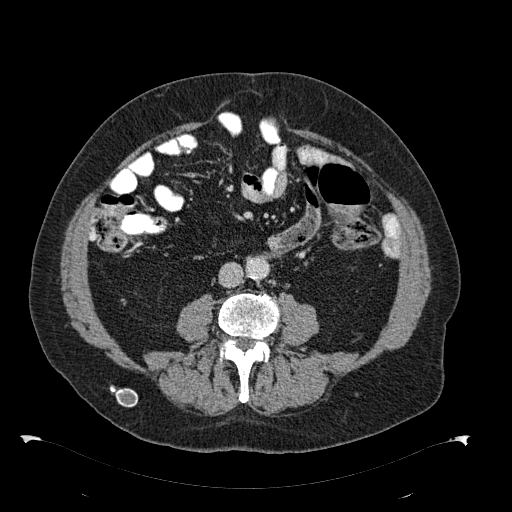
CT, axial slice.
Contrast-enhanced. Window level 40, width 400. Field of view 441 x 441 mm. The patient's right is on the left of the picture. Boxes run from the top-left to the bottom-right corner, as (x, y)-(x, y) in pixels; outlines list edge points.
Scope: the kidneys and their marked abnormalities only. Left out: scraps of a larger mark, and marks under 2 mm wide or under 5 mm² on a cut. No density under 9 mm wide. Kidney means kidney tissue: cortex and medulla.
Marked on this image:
The slice lies below the level of the kidneys, by less than 3 cm; no kidney tissue is cut.